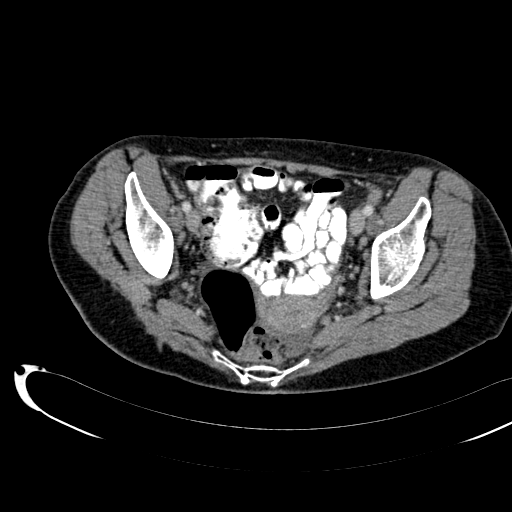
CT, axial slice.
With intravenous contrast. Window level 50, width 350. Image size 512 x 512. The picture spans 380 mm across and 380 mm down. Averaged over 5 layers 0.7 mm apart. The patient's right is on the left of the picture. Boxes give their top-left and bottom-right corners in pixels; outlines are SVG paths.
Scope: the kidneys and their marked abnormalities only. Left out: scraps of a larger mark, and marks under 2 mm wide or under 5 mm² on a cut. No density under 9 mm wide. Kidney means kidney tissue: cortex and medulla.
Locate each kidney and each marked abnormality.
The slice lies below the level of the kidneys, by about 16 cm; no kidney tissue is cut.